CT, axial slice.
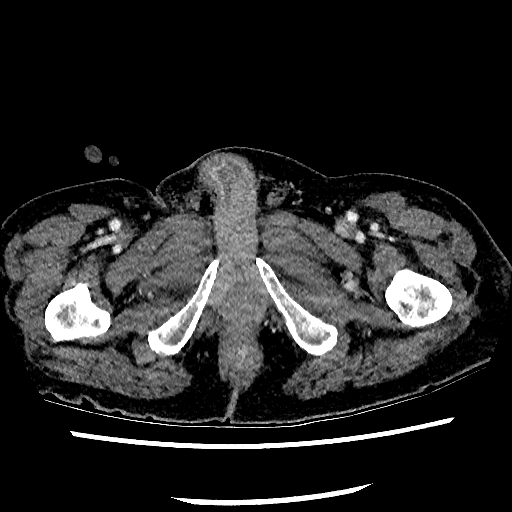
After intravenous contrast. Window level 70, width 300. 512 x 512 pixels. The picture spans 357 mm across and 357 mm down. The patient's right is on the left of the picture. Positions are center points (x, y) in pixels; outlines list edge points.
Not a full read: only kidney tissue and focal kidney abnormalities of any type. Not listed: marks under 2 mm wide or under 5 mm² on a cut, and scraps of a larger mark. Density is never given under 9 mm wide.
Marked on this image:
This slice is about 16 cm below the level of the kidneys and shows no kidney.